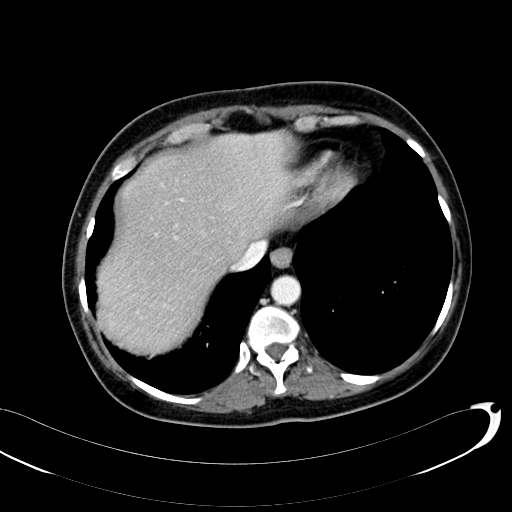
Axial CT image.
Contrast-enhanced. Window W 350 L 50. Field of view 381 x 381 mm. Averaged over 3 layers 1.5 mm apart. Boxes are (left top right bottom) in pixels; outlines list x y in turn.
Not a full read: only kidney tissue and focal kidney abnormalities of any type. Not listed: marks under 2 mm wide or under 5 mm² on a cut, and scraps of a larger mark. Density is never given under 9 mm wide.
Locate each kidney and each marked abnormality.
No kidney is on this slice, which lies about 6 cm above the level of the kidneys.